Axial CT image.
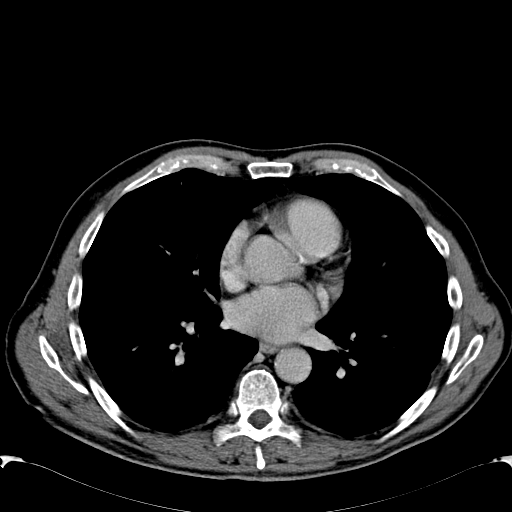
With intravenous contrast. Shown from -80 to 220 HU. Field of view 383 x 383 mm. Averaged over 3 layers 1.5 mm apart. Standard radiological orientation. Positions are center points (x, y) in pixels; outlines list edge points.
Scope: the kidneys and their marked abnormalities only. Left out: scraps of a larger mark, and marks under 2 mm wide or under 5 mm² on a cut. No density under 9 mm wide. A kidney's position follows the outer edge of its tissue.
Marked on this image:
The slice lies above the level of the kidneys, by roughly 10 cm; no kidney tissue is cut.